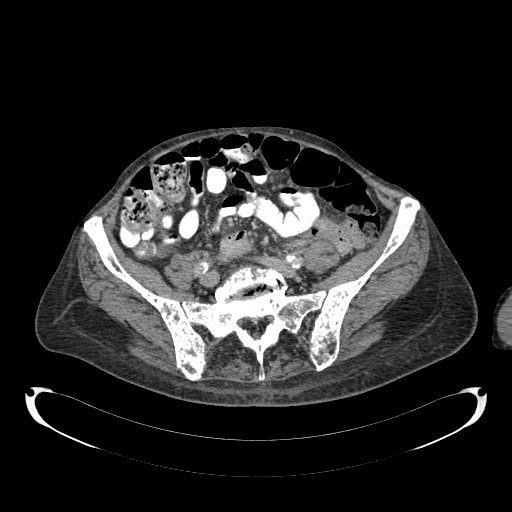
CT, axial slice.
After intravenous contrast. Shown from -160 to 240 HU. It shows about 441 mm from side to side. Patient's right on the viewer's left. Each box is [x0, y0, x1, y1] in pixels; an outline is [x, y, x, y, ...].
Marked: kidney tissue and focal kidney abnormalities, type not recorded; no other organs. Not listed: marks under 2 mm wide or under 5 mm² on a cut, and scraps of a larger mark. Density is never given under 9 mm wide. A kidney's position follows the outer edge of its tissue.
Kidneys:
No kidney is on this slice, which lies less than 3 cm below the level of the kidneys.